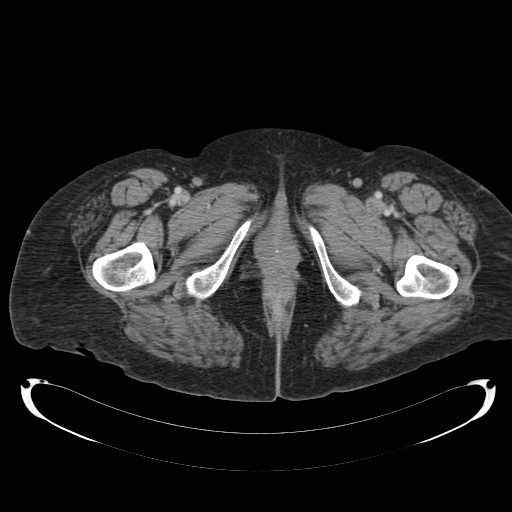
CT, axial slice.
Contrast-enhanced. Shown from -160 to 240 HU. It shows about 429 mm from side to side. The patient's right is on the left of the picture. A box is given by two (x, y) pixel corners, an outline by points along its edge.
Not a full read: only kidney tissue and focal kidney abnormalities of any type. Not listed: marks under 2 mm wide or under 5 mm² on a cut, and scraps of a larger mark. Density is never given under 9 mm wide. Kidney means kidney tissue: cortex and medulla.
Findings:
This slice is about 22 cm below the level of the kidney and shows no kidney.